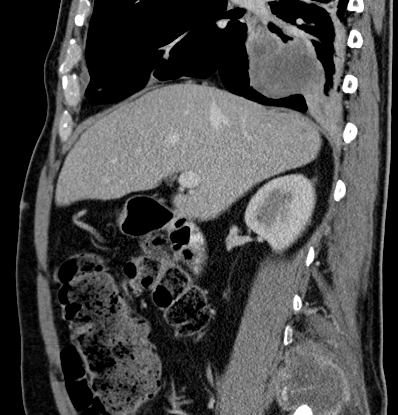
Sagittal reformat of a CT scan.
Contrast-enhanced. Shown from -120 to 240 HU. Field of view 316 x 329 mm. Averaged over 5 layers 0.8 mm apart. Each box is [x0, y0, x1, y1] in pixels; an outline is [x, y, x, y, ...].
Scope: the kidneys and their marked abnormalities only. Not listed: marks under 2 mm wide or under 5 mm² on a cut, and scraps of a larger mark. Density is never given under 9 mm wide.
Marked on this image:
Right kidney tissue: [243, 172, 316, 254].
No focal abnormality is marked in the right kidney on this image.